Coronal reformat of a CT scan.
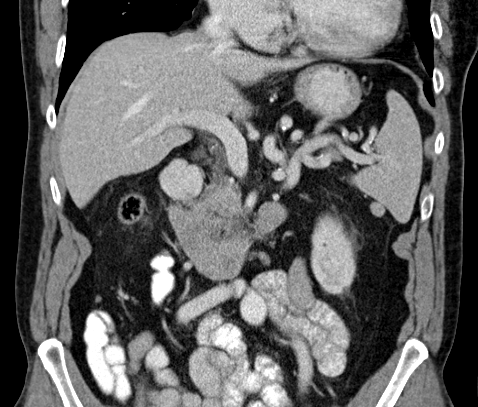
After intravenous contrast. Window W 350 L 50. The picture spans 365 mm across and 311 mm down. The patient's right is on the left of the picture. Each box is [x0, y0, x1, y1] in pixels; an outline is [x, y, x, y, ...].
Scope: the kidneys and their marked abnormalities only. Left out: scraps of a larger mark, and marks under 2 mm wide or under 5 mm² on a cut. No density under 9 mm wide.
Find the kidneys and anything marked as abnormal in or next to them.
No right kidney on this image. Left kidney tissue: [310, 216, 357, 297].